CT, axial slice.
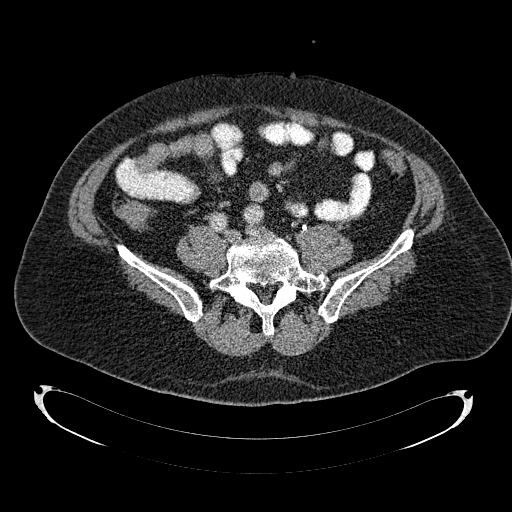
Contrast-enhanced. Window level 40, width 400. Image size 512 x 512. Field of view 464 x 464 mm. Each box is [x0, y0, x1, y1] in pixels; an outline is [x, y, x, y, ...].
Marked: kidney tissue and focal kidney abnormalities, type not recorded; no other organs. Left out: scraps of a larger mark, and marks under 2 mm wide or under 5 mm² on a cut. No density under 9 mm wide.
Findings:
This slice is roughly 6 cm below the level of the kidneys and shows no kidney.